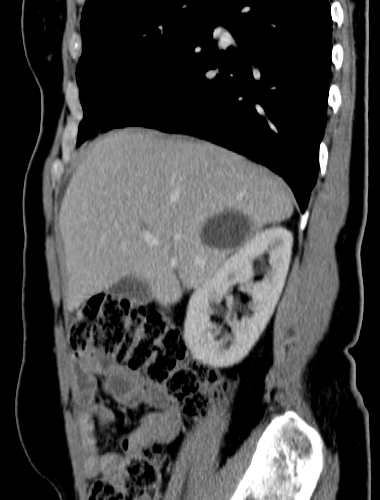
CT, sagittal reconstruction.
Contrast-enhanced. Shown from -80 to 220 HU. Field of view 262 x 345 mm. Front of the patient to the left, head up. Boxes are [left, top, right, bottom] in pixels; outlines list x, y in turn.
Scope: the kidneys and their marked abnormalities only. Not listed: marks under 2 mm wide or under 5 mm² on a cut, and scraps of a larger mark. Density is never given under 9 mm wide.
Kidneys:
Right kidney tissue: [182, 226, 295, 370].
The right kidney shows no marked focal lesion here.